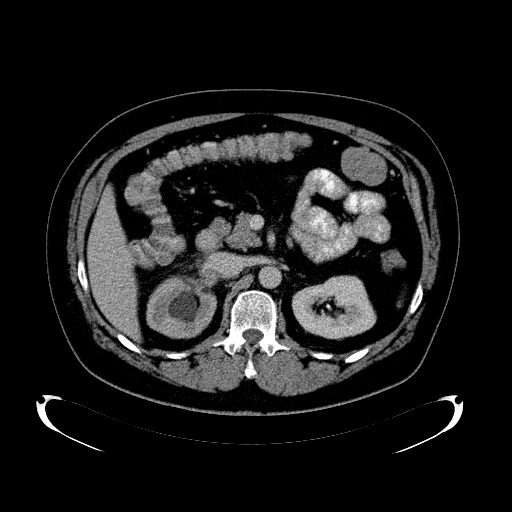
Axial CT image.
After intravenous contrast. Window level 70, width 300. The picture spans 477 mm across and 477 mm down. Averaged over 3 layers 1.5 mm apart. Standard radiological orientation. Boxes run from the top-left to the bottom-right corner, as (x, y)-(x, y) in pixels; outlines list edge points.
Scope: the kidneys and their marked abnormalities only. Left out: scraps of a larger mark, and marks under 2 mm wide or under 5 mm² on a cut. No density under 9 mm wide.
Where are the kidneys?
Right kidney tissue: outline (173, 277) (178, 277) (184, 280) (187, 285) (186, 289) (174, 300) (170, 309) (171, 314) (176, 319) (187, 322) (191, 321) (195, 317) (196, 311) (200, 306) (203, 298) (198, 296) (214, 296) (213, 298) (217, 303) (217, 308) (213, 318) (203, 331) (197, 335) (181, 339) (170, 338) (164, 334) (155, 331) (148, 324) (147, 308) (151, 294) (164, 281). Left kidney (290, 274)-(377, 340).
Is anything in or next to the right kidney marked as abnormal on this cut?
Yes. 23 by 17 mm lesion of the right kidney, anteromedial part, at (193, 270)-(218, 289); separate from the kidney tissue on this cut, joined to it elsewhere; mean about 60 HU.
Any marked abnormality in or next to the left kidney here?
No. No focal abnormality is marked in the left kidney on this image.